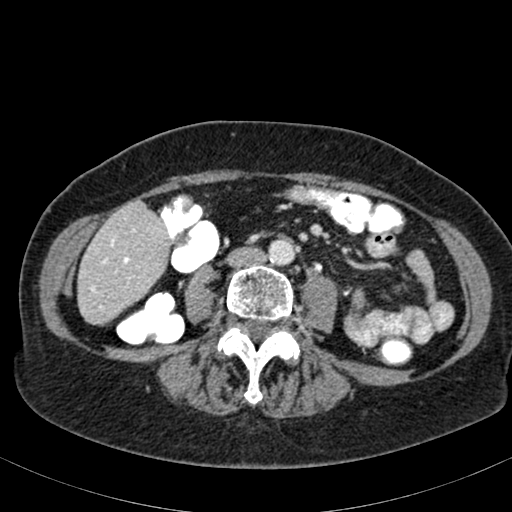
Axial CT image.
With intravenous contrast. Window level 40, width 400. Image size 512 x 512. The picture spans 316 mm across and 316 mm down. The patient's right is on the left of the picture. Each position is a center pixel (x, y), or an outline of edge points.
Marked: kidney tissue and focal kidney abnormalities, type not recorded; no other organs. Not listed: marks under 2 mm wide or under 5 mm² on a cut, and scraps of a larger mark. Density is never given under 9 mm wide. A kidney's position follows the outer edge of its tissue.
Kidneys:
No kidney is on this slice, which lies less than 3 cm below the level of the kidneys.